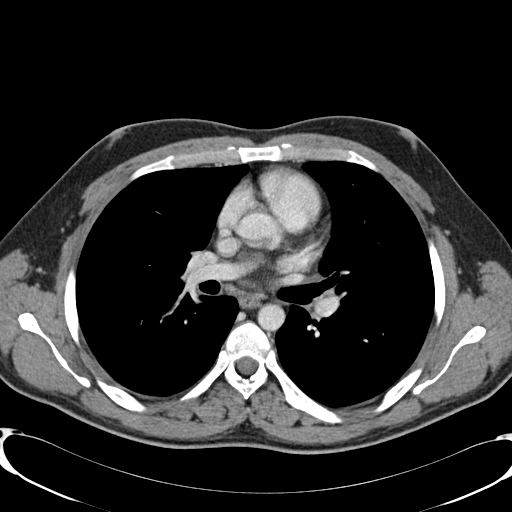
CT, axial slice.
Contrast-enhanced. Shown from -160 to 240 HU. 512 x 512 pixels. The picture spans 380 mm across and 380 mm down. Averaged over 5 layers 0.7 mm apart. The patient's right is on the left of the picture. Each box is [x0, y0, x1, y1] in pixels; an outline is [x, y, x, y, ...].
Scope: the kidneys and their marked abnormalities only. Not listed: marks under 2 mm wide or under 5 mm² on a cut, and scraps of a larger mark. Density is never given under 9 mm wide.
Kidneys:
This slice is about 13 cm above the level of the kidneys and shows no kidney.